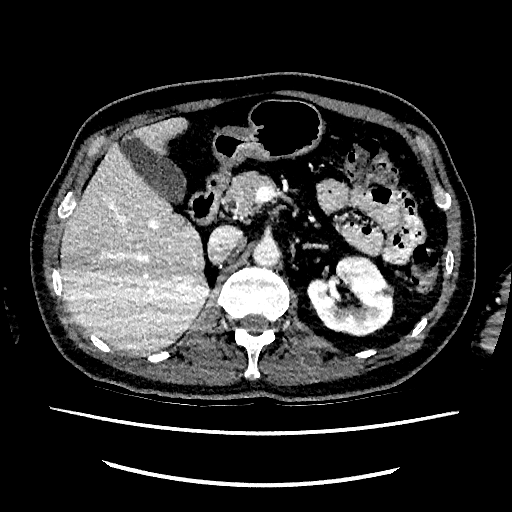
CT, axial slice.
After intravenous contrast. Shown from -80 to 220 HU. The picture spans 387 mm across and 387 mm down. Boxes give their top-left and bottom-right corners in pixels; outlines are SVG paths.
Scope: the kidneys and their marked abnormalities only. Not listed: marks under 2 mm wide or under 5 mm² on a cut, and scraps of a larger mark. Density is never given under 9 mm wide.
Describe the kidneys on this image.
The right renal fossa holds no kidney. Left kidney tissue: outline M348 257L365 258L372 262L386 282V285L381 289V295L386 298L393 297L392 315L389 320L381 328L377 329L376 331L367 333L363 336H354L353 334L343 331H337L325 325L323 321L319 318L318 313L315 310L314 305L311 302L308 294L309 284L313 280H323L327 282L329 296L335 300L341 307L358 308L361 304V301L352 289L336 274L337 263L341 259Z.
- 11 x 10 mm abnormality of the left kidney, lateral part, at x1=380 y1=283 x2=395 y2=299; mean about 50 HU, lower than the kidney tissue beside it (about 230 HU).